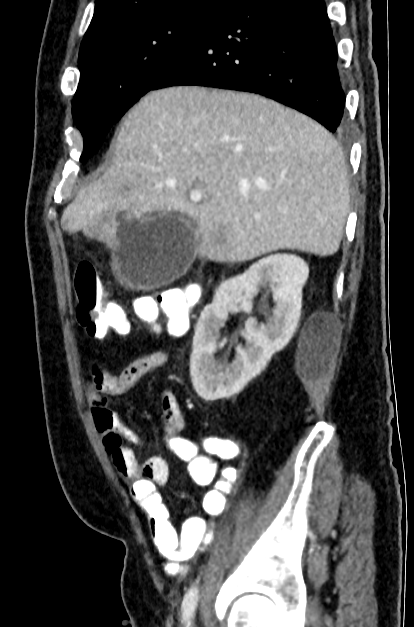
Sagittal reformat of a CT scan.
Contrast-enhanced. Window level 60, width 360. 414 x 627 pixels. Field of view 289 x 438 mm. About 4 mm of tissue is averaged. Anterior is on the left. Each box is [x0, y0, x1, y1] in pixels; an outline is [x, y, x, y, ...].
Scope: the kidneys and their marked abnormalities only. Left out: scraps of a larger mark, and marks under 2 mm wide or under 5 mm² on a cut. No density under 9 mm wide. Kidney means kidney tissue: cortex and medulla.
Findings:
Right kidney [188, 252, 311, 404].
The right kidney shows no marked abnormality here.